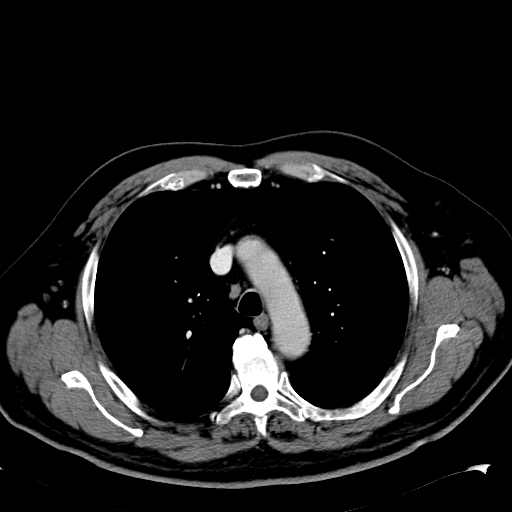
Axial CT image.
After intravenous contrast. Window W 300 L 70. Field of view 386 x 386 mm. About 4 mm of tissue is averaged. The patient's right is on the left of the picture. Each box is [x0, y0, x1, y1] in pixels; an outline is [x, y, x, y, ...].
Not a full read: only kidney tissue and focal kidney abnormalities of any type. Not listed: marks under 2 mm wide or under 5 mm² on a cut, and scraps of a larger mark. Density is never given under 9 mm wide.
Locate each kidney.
This slice is about 23 cm above the level of the kidney and shows no kidney.
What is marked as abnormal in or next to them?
None.